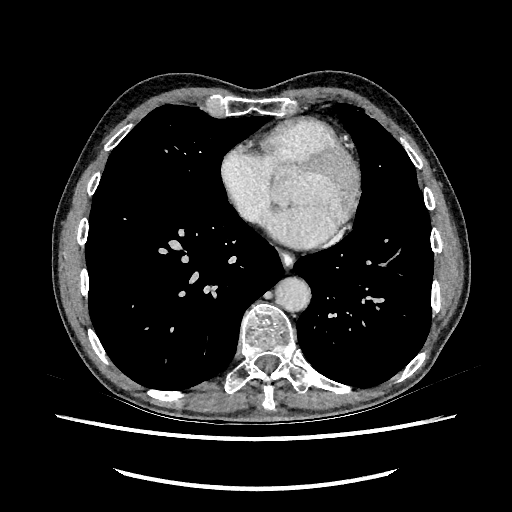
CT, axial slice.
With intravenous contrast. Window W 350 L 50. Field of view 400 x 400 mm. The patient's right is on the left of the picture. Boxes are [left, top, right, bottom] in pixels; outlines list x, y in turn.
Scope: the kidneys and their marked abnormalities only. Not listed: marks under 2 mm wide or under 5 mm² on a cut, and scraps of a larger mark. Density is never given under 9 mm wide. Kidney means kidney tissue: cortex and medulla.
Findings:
The slice lies above the level of the kidneys, by about 7 cm; no kidney tissue is cut.